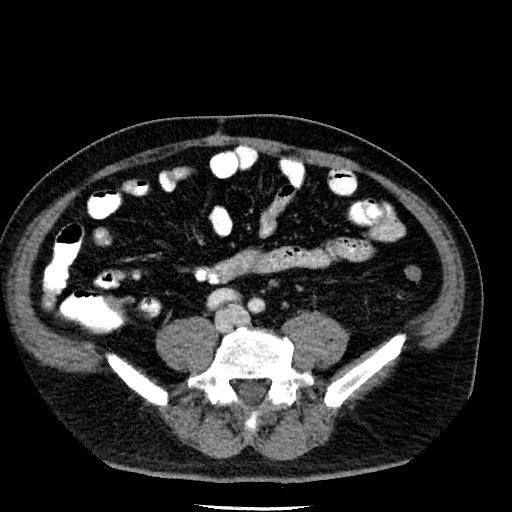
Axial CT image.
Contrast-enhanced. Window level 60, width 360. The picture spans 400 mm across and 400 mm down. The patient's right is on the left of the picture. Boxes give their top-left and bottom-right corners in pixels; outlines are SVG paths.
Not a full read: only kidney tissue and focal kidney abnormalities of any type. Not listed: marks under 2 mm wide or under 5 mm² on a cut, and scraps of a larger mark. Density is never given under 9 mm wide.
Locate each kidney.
No kidney is on this slice, which lies less than 3 cm below the level of the kidney.
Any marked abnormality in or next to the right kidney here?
No.
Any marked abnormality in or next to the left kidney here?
No.